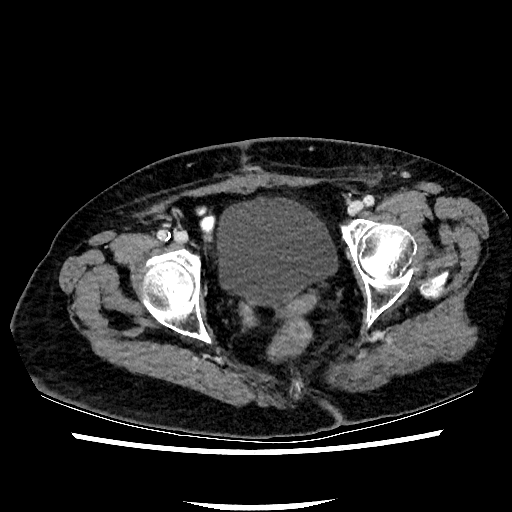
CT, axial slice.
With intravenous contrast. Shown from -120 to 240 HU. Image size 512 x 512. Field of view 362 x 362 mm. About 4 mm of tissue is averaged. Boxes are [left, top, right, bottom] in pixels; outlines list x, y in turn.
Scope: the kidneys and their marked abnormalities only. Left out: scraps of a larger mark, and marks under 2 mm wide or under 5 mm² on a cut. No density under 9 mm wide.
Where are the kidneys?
No kidney is on this slice, which lies about 15 cm below the level of the kidneys.
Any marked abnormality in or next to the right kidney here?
No.
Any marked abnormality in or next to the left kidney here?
No.